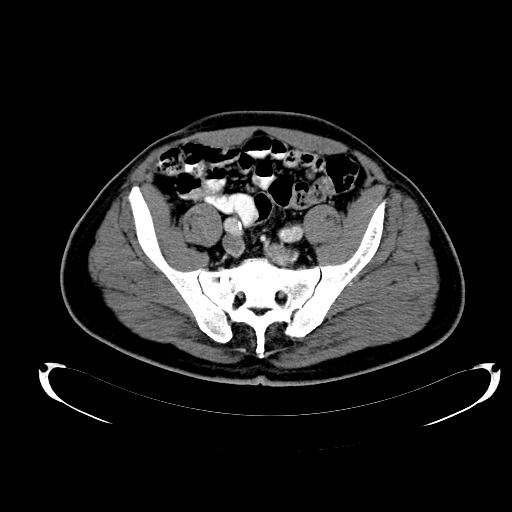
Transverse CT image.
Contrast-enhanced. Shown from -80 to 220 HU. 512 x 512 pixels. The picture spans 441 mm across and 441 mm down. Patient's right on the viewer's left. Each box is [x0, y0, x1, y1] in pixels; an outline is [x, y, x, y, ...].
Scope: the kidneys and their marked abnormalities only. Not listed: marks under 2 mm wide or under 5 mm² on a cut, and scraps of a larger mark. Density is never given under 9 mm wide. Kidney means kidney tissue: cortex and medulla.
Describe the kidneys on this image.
The slice lies below the level of the kidneys, by roughly 9 cm; no kidney tissue is cut.